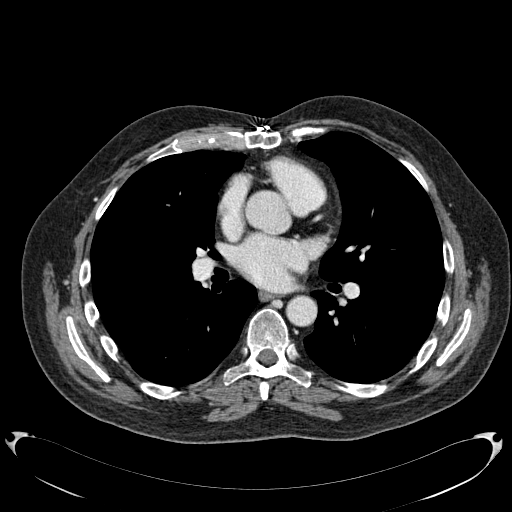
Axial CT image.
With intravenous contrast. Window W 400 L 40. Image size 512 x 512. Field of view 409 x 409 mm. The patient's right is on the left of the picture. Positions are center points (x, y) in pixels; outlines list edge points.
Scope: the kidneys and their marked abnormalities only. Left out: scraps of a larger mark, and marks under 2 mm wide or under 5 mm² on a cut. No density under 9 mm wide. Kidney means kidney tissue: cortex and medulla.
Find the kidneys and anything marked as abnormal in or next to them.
The slice lies above the level of the kidneys, by roughly 11 cm; no kidney tissue is cut.